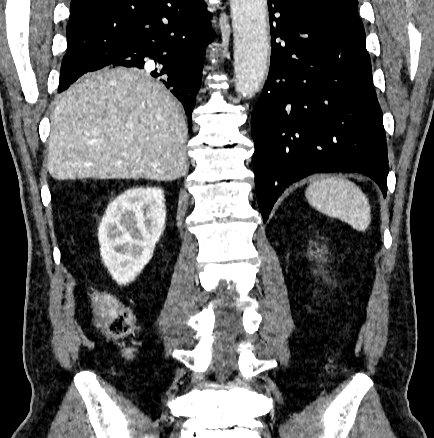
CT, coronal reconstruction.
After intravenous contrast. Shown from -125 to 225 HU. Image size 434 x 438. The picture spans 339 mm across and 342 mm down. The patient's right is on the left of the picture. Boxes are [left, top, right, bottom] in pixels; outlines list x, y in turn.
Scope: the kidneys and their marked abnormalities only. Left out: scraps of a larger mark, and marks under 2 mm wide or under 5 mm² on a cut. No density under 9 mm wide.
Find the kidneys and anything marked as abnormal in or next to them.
Right kidney tissue: [94, 185, 169, 283]. Left kidney tissue: in two parts, outline [312, 238, 321, 239, 320, 242, 321, 245, 324, 247, 324, 250, 322, 252, 324, 254, 324, 261, 322, 262, 316, 262, 308, 257, 308, 254, 310, 252, 309, 251, 309, 241] and [314, 266, 332, 280].
No focal abnormality is recorded in either kidney on this cut.